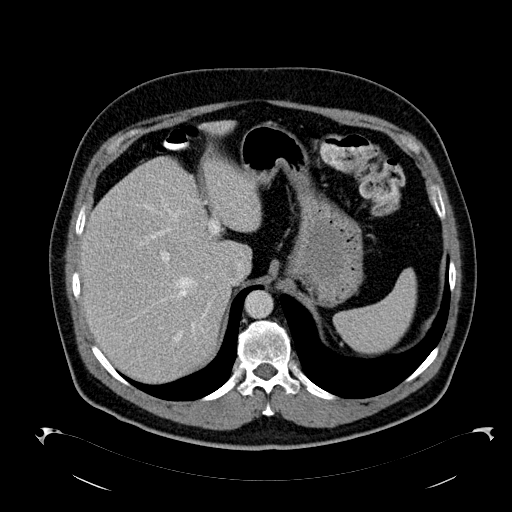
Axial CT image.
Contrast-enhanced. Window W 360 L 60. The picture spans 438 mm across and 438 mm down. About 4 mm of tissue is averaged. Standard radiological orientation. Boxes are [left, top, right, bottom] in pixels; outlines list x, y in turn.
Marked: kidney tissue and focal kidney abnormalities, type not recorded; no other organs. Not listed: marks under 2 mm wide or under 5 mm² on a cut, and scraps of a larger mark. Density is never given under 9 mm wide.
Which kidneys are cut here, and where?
No kidney is on this slice, which lies about 3 cm above the level of the kidneys.
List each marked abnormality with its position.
None.